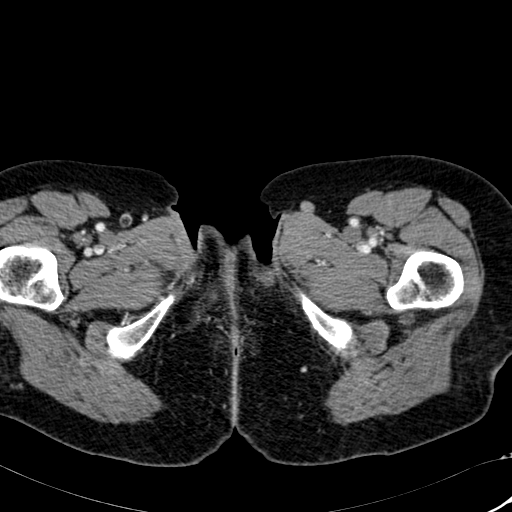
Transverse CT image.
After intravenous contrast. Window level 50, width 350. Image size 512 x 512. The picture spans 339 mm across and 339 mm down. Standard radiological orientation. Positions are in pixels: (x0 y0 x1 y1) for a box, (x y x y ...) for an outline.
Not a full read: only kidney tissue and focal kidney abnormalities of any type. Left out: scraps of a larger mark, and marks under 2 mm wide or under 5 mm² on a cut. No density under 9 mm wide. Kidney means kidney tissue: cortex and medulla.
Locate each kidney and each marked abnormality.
This slice is about 23 cm below the level of the kidney and shows no kidney.